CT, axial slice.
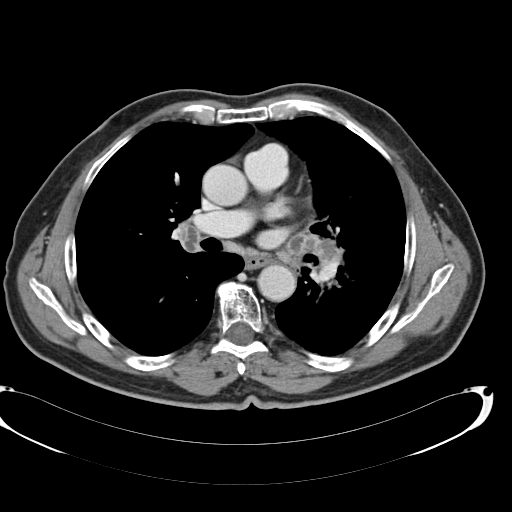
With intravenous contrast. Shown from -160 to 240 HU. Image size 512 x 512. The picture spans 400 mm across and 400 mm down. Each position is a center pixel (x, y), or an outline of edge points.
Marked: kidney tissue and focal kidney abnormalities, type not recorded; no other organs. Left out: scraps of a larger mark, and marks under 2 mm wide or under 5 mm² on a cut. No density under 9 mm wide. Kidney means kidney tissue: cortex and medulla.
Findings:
No kidney is on this slice, which lies about 16 cm above the level of the kidney.